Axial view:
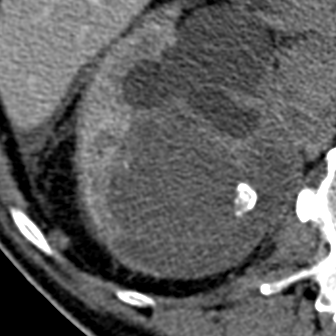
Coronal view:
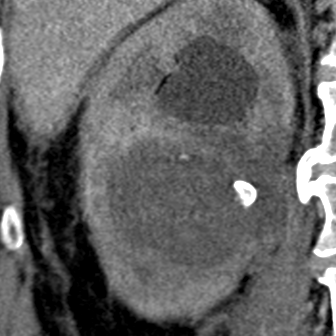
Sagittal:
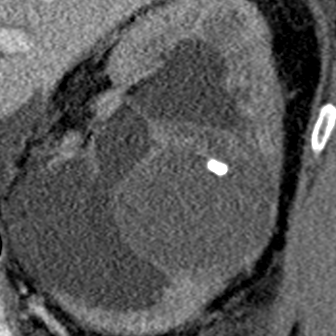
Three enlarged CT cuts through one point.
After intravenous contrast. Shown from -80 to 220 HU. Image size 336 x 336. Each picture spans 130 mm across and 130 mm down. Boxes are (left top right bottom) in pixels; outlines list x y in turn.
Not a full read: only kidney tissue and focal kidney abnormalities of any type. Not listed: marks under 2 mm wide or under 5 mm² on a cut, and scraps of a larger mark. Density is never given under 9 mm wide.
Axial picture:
Right kidney tissue: outline (162 10 174 11 177 14 175 43 167 52 162 55 158 61 149 63 135 71 128 80 127 98 138 110 131 124 125 130 105 131 98 138 94 147 93 180 96 187 96 199 98 205 117 240 135 259 148 267 147 272 137 271 134 267 127 265 108 249 90 224 79 203 79 179 77 174 77 126 81 99 88 88 91 76 109 48 119 39 130 33 136 26 145 21 149 15 158 13).
Focal abnormality of the right kidney, 80 x 68 mm, outline (177 101 190 102 216 130 226 136 243 136 261 118 267 115 280 117 287 122 294 139 296 150 298 152 298 169 289 190 287 202 266 236 250 254 234 264 213 273 181 275 167 271 153 270 144 266 130 256 117 241 111 228 102 215 96 201 96 188 93 181 94 145 98 137 104 131 124 130 131 123 137 112 141 109 159 110); attenuation near 35 HU, lower than the kidney tissue beside it (about 70 HU), partly over 300 HU.
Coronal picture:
Right kidney tissue: outline (185 0 251 0 261 8 265 12 265 22 290 73 291 88 296 93 298 99 292 112 290 128 278 123 278 120 281 119 285 115 274 110 269 110 265 112 254 118 251 123 247 125 233 125 244 107 258 96 259 89 257 82 254 77 222 45 211 40 203 39 196 41 187 47 170 73 161 80 157 90 158 101 161 108 180 125 175 127 164 127 154 131 117 131 112 135 105 155 108 158 113 158 114 162 92 179 91 189 103 203 113 223 115 229 114 247 115 253 118 256 126 258 145 258 148 263 152 264 170 264 194 269 208 269 226 263 239 256 247 254 250 255 245 263 242 275 228 298 215 306 201 309 187 315 178 317 160 317 140 311 133 305 133 300 128 295 123 294 115 289 109 282 108 276 99 259 98 249 91 232 90 215 79 198 79 188 77 180 81 170 79 155 83 136 83 118 89 100 89 82 120 43 175 4).
Focal abnormality of the right kidney, 85 x 72 mm, outline (267 110 283 112 285 117 278 121 285 125 289 130 289 138 284 152 284 157 287 161 286 176 290 191 284 206 285 225 277 237 274 245 269 247 261 247 256 252 240 256 230 262 210 269 192 269 178 265 166 264 149 264 146 263 147 261 143 258 124 258 115 254 114 227 104 209 103 204 91 190 91 180 93 176 114 161 112 158 105 157 108 143 114 132 152 131 162 127 181 125 245 125 249 123 251 119).
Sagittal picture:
Right kidney tissue: in two parts, outline (250 256 258 257 255 262 247 266 240 274 230 277 228 279 227 285 223 289 217 291 208 302 192 314 187 321 168 329 163 334 107 334 78 321 57 299 58 296 72 296 87 300 87 303 90 306 101 305 115 312 137 310 145 305 155 303 162 298 163 290 170 279 167 271 168 269 193 270 207 263 240 265 243 264) and outline (177 0 240 0 254 12 256 20 269 45 275 76 282 89 282 112 241 114 240 104 246 98 230 89 230 76 228 72 213 50 208 45 201 42 187 42 180 45 155 69 144 76 124 81 114 80 109 77 109 70 117 46 127 33 148 13).
78 x 62 mm focal abnormality of the right kidney, outline (247 113 281 113 283 115 285 127 284 135 272 158 273 164 279 176 280 185 275 194 271 207 275 224 267 245 259 252 258 255 250 257 242 265 209 263 192 271 166 269 155 261 141 257 134 251 129 241 115 223 113 208 107 193 107 188 141 155 152 132 163 131 177 127 191 127 195 125 231 122 239 116).
Axial (91 99 300 277), coronal (89 108 292 271) and sagittal (105 111 287 273) show the same focal abnormality: right kidney, 79 mm wide, 69 mm deep and 61 mm tall on these cuts.